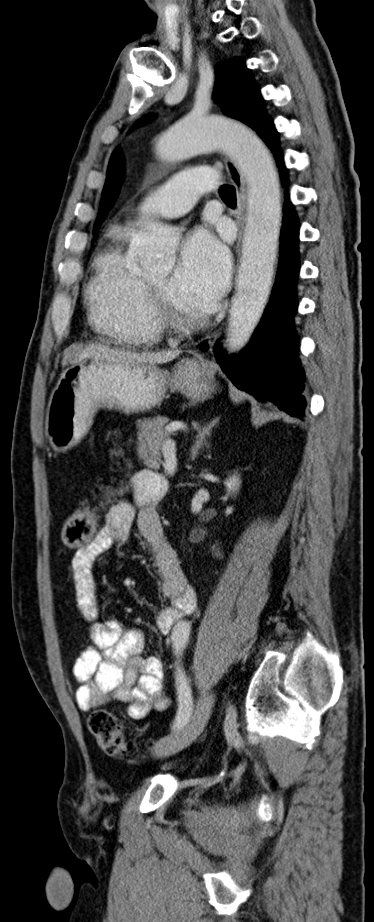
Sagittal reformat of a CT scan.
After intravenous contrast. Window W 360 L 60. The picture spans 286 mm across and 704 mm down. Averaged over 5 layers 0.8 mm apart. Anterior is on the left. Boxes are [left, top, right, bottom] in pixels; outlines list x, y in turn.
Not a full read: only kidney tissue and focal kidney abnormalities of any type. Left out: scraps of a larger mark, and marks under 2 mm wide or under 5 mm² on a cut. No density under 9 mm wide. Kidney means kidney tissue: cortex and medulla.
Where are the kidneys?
Left kidney tissue: [226, 474, 242, 494].
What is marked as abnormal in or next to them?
None to list on this cut.